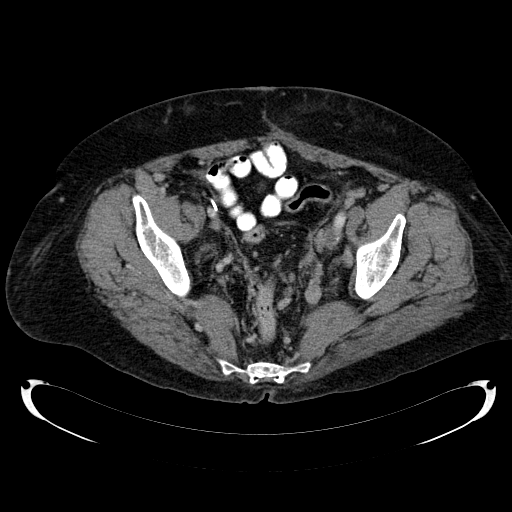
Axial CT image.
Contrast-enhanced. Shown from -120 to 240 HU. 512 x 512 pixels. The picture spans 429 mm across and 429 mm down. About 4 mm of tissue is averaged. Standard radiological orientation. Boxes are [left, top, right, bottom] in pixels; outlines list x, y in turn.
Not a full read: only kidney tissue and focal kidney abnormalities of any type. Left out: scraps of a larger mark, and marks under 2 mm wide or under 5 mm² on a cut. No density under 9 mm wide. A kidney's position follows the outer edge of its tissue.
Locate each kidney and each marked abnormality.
This slice is about 12 cm below the level of the kidney and shows no kidney.